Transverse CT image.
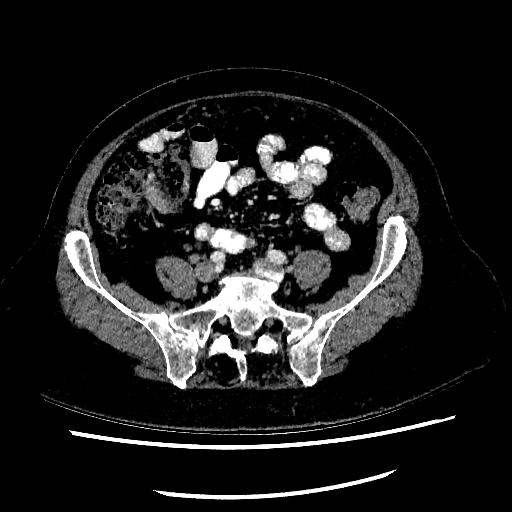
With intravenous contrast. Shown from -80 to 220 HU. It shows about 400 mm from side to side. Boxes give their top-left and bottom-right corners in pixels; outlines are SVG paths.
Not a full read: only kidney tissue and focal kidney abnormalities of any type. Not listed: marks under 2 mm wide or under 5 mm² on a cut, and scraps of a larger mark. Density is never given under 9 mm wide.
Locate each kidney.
This slice is about 3 cm below the level of the kidneys and shows no kidney.
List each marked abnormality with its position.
None.